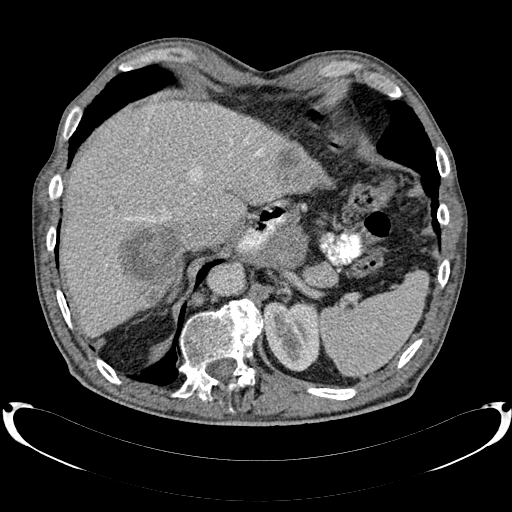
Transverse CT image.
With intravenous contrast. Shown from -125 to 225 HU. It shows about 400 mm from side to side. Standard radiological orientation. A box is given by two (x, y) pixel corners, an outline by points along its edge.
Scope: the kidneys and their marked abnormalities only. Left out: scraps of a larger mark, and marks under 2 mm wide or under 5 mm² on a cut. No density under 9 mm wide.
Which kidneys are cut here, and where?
The right kidney ends at about this level. Left kidney tissue: outline (271, 303) (282, 305) (288, 308) (289, 310) (297, 305) (314, 307) (316, 316) (319, 320) (320, 343) (319, 349) (317, 350) (316, 360) (307, 369) (302, 371) (294, 371) (288, 369) (279, 361) (279, 359) (271, 351) (269, 346) (268, 335) (265, 332) (264, 324) (265, 308); the slice crosses its upper pole.
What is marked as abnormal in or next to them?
The left kidney shows no marked focal abnormality here.